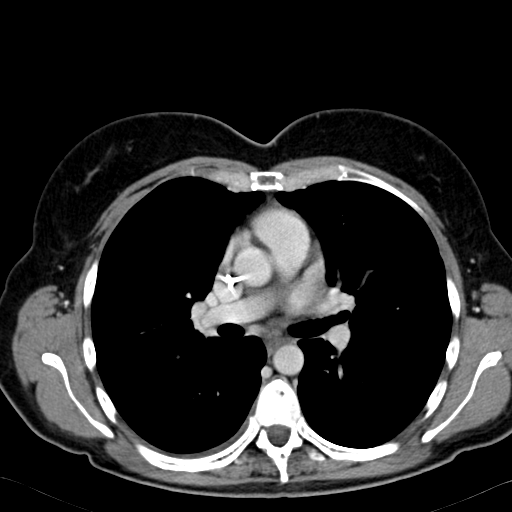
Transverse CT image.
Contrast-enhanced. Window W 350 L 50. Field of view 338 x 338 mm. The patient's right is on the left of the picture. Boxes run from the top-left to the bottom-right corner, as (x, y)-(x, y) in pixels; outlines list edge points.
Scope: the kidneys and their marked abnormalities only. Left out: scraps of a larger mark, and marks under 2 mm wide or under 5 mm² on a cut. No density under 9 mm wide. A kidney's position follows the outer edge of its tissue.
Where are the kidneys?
No kidney is on this slice, which lies about 12 cm above the level of the kidneys.
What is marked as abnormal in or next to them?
None.